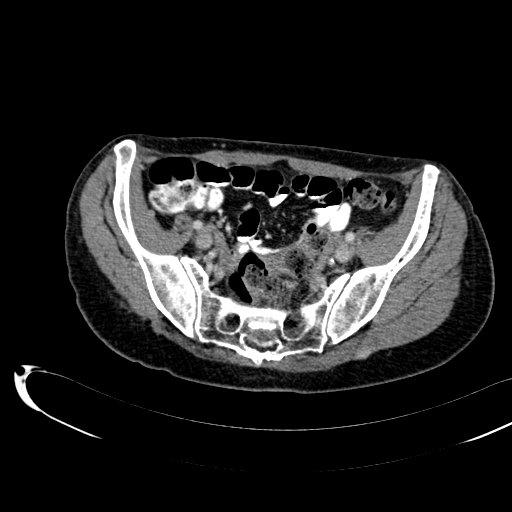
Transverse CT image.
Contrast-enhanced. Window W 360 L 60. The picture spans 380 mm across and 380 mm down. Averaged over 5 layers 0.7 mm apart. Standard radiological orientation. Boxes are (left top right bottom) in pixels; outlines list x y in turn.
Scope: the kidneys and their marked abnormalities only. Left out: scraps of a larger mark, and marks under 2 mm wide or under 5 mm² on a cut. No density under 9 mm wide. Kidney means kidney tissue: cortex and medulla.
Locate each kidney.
The slice lies below the level of the kidneys, by roughly 12 cm; no kidney tissue is cut.
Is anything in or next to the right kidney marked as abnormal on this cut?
No.
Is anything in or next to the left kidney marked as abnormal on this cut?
No.